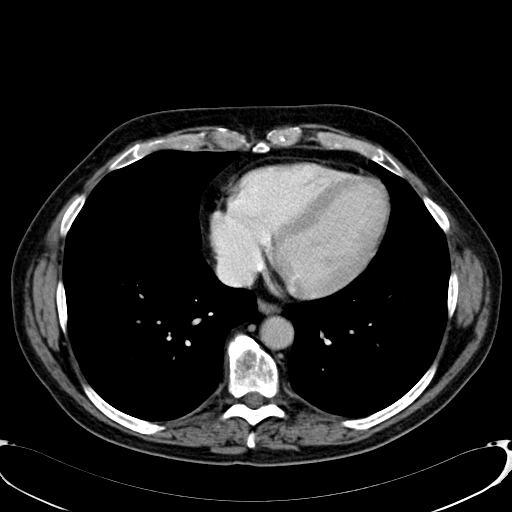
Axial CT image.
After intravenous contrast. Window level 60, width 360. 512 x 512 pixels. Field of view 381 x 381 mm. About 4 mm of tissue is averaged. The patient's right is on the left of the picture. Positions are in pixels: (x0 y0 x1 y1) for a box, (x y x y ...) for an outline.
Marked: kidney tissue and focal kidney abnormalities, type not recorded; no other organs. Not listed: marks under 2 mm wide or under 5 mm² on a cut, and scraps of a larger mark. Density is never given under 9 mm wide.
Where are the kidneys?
This slice is about 10 cm above the level of the kidneys and shows no kidney.
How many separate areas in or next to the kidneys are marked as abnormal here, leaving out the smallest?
None.